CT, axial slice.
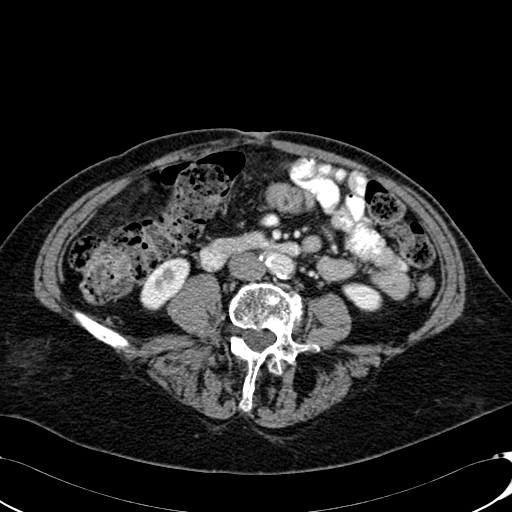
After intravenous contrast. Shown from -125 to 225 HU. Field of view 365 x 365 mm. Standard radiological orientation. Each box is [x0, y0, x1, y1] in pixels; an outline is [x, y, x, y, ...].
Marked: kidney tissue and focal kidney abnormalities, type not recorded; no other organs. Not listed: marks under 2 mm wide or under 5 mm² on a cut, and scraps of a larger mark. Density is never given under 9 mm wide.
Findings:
Right kidney [140, 256, 191, 312], at the level of its lower pole. Left kidney tissue: [342, 281, 385, 313]; the slice crosses its lower pole.
No focal abnormality is marked in either kidney on this image.